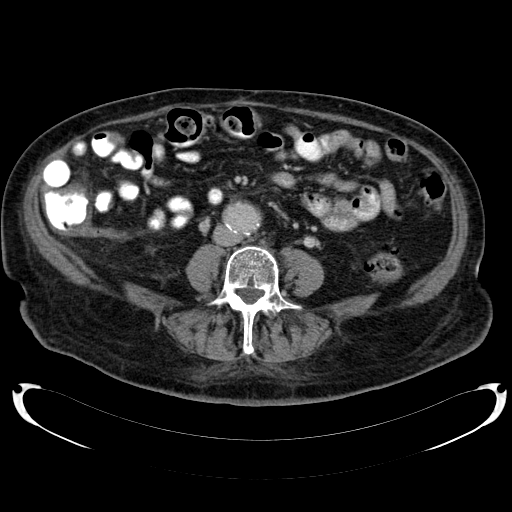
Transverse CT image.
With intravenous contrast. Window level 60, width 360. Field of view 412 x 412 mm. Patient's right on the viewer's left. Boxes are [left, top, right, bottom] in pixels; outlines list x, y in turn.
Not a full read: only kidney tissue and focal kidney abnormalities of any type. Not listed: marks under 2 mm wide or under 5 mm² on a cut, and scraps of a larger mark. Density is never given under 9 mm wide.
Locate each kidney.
This slice is less than 3 cm below the level of the kidneys and shows no kidney.
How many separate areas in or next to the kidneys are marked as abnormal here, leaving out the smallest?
None.